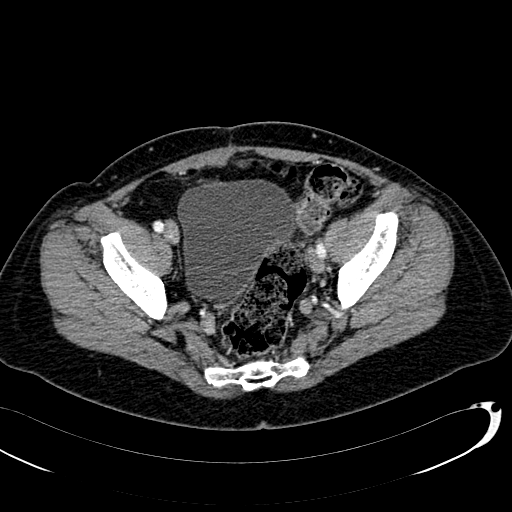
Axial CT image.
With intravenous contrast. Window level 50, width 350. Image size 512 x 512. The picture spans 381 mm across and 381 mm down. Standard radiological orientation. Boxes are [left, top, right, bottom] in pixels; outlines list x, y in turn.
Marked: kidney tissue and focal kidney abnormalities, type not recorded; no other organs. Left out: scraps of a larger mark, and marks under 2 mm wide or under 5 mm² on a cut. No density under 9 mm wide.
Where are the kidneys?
This slice is roughly 10 cm below the level of the kidneys and shows no kidney.
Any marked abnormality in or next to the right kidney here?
No.
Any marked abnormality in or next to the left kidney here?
No.